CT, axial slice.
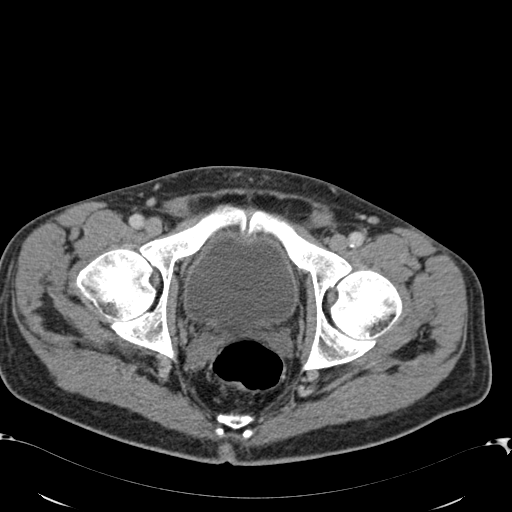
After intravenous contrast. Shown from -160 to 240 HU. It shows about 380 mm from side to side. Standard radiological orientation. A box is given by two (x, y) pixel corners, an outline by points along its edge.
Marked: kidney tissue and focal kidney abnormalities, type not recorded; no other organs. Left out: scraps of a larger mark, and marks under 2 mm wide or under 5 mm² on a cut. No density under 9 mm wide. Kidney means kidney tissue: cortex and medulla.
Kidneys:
This slice is about 10 cm below the level of the kidneys and shows no kidney.